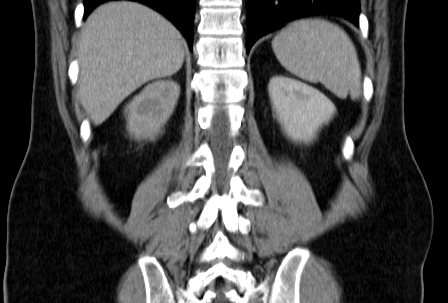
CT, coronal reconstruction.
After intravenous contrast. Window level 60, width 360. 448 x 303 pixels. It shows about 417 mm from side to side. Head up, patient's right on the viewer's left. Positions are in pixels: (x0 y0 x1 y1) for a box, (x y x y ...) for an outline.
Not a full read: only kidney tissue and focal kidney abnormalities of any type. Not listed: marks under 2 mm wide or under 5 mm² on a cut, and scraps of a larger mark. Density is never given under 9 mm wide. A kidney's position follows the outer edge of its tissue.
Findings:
Right kidney (122 77 180 140). The left renal parenchyma is at (267 74 337 144).
No focal abnormality is marked in either kidney on this image.